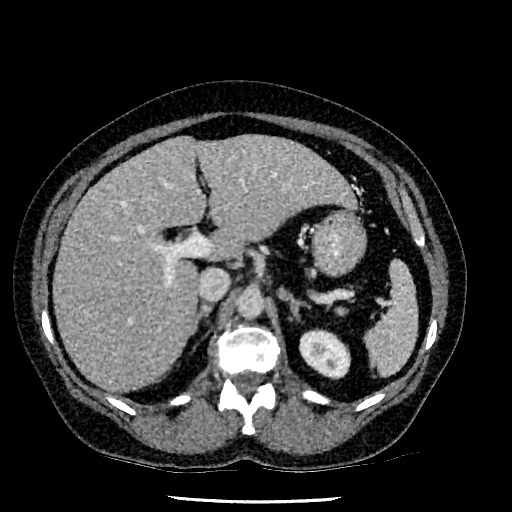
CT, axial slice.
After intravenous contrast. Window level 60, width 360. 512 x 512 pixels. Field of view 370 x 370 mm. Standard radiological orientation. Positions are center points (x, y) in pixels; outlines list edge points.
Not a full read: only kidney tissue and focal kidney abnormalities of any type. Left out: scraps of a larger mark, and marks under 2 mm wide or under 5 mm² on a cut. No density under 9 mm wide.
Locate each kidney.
The right kidney is not seen on this cut. Left kidney tissue: outline (315, 331) (322, 331) (337, 337) (348, 349) (350, 355) (350, 366) (343, 376) (339, 378) (332, 378) (330, 376) (327, 376) (320, 371) (316, 370) (303, 357) (301, 352) (301, 339) (307, 333), cut through its upper third.
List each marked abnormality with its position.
No focal abnormality is marked in the left kidney on this image.